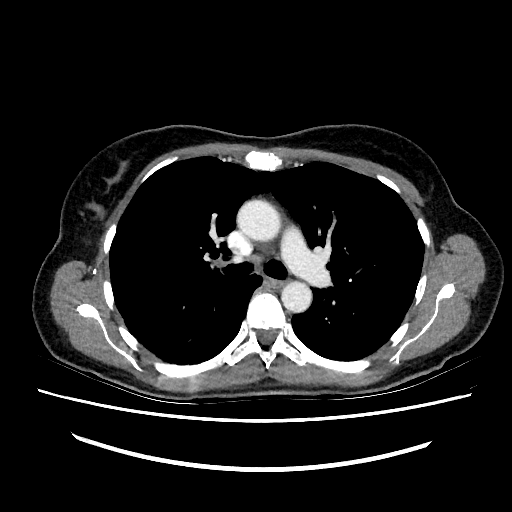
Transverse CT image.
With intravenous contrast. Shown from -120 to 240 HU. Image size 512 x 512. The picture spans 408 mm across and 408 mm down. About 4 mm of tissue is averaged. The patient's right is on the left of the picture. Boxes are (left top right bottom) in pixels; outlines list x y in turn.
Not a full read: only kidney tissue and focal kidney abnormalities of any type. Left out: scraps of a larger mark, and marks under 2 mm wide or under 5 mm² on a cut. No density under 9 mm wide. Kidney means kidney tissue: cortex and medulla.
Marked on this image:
No kidney is on this slice, which lies about 16 cm above the level of the kidneys.